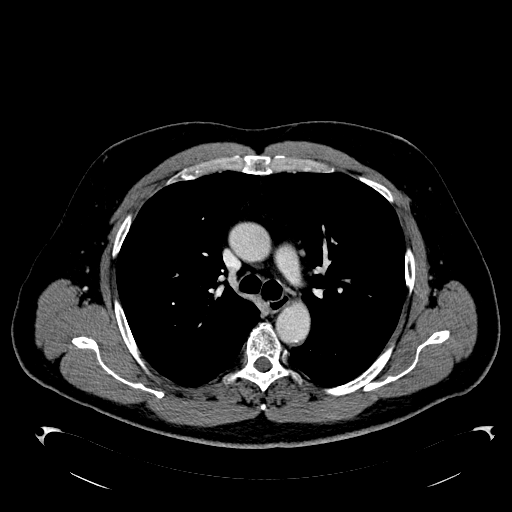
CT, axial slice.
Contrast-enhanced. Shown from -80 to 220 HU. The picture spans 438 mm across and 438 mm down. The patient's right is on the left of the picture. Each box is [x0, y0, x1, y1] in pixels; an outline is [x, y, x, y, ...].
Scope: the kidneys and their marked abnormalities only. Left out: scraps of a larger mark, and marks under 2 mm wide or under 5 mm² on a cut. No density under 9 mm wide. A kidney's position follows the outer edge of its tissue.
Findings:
No kidney is on this slice, which lies roughly 19 cm above the level of the kidneys.